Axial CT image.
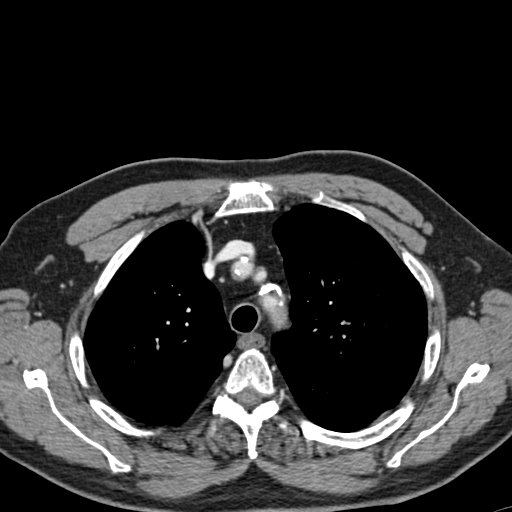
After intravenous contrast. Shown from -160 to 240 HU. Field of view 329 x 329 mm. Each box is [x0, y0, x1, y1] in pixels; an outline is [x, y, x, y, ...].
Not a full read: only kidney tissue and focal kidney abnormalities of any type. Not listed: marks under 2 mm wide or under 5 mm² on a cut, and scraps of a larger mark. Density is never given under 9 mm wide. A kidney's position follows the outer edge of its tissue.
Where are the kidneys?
This slice is roughly 17 cm above the level of the kidneys and shows no kidney.
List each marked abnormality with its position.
None.